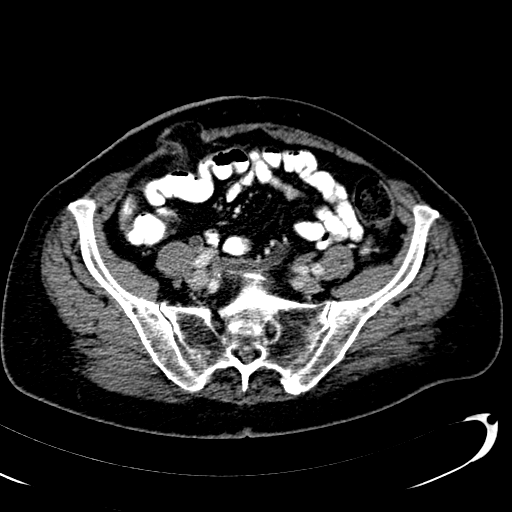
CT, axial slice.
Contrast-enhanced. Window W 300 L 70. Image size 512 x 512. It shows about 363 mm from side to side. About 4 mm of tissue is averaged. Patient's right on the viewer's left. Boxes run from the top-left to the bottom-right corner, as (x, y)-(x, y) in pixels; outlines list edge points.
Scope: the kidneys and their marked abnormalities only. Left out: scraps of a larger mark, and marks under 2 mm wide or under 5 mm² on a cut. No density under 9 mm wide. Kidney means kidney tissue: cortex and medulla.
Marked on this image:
No kidney is on this slice, which lies about 5 cm below the level of the kidneys.